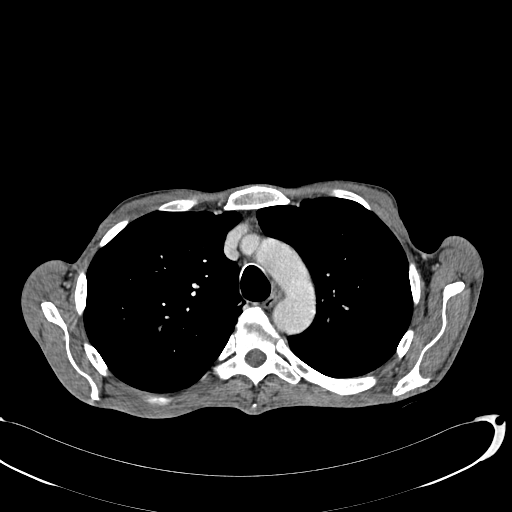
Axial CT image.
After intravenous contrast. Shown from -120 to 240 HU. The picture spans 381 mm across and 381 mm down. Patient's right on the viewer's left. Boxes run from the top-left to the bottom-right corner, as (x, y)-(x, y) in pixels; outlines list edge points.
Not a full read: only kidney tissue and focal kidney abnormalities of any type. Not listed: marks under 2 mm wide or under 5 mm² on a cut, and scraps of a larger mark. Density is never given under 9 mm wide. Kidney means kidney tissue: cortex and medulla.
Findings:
No kidney is on this slice, which lies roughly 25 cm above the level of the kidney.